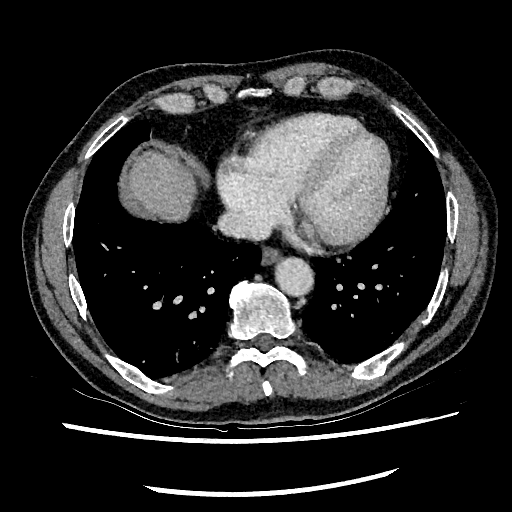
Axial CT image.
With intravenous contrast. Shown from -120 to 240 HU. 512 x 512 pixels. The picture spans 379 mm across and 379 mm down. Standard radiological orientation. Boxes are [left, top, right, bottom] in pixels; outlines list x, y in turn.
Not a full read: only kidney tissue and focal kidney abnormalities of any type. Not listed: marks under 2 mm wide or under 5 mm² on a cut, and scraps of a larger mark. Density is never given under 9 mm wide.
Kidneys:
This slice is roughly 9 cm above the level of the kidneys and shows no kidney.